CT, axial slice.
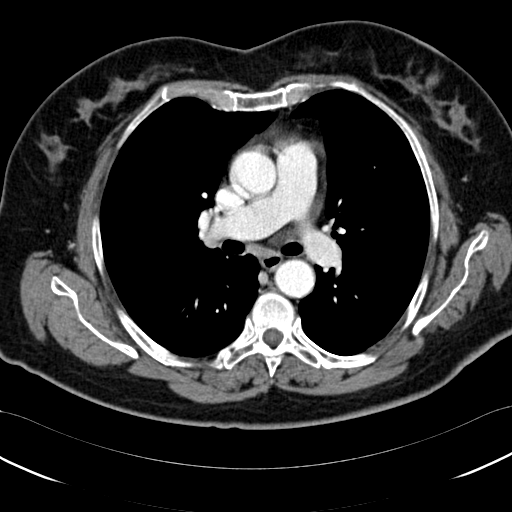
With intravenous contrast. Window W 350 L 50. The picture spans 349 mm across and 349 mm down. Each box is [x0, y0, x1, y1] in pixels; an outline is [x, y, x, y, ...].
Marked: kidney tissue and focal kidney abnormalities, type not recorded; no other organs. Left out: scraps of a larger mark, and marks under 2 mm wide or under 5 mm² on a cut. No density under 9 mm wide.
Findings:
No kidney is on this slice, which lies about 12 cm above the level of the kidneys.